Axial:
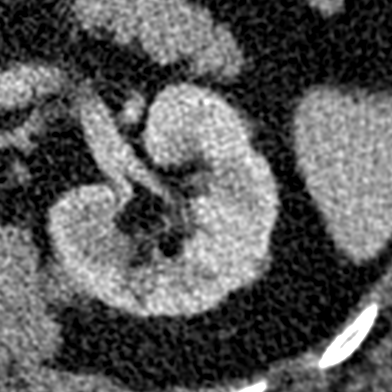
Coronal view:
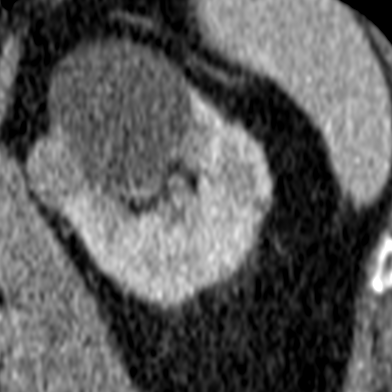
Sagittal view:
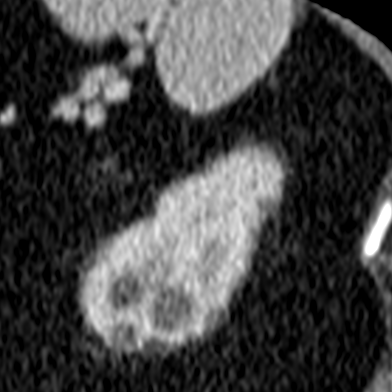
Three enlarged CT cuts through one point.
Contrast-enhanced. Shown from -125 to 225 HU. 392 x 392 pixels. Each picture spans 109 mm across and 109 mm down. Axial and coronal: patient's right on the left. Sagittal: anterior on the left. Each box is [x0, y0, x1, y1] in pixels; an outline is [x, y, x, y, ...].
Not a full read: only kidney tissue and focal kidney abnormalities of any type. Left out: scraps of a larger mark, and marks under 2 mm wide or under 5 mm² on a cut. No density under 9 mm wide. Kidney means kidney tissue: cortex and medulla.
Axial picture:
Left kidney tissue: outline [169, 88, 199, 88, 200, 90, 217, 93, 224, 102, 232, 105, 244, 117, 244, 122, 250, 129, 250, 140, 258, 148, 264, 157, 264, 162, 269, 164, 272, 170, 275, 193, 278, 196, 278, 216, 275, 219, 275, 230, 272, 233, 272, 255, 263, 254, 257, 257, 252, 264, 253, 269, 261, 275, 257, 282, 246, 287, 237, 288, 235, 293, 218, 307, 201, 310, 198, 313, 154, 316, 149, 313, 133, 313, 129, 310, 121, 310, 118, 307, 110, 307, 104, 304, 101, 299, 89, 295, 87, 292, 89, 284, 73, 268, 68, 268, 65, 265, 52, 265, 55, 247, 53, 245, 53, 235, 47, 230, 47, 218, 52, 216, 53, 206, 58, 199, 67, 192, 73, 189, 87, 189, 92, 183, 104, 183, 108, 189, 114, 189, 120, 195, 123, 213, 118, 222, 120, 229, 131, 237, 136, 262, 161, 256, 172, 259, 182, 254, 182, 249, 188, 243, 188, 238, 196, 232, 196, 216, 193, 206, 199, 195, 205, 191, 205, 170, 194, 158, 190, 158, 185, 164, 160, 166, 154, 163, 154, 160, 148, 155, 146, 146, 148, 110, 154, 105, 157, 94].
| Finding and side | Description | Size on this cut | Attenuation | Position |
|---|---|---|---|---|
| focal abnormality, left kidney | only its edge is cut here | - | - | outline [48, 265, 66, 265, 69, 268, 74, 268, 78, 271, 81, 277, 89, 283, 89, 290, 86, 295, 74, 296, 72, 301, 66, 304, 53, 304, 47, 301, 39, 293, 39, 277, 42, 271] |
| focal abnormality, left kidney | posterolateral part | 0.6 x 0.5 cm | - | [250, 252, 274, 275] |
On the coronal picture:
Left kidney tissue: outline [189, 88, 195, 89, 220, 114, 259, 145, 267, 169, 272, 175, 272, 199, 258, 201, 254, 204, 253, 209, 263, 213, 263, 222, 259, 231, 258, 242, 243, 265, 221, 281, 192, 297, 181, 302, 164, 302, 132, 291, 99, 266, 80, 237, 73, 232, 61, 209, 76, 203, 72, 198, 82, 191, 86, 180, 93, 180, 116, 206, 124, 206, 128, 202, 132, 191, 147, 190, 157, 185, 169, 183, 171, 165, 179, 144, 194, 127].
| Finding and side | Description | Size on this cut | Attenuation | Position |
|---|---|---|---|---|
| focal abnormality, left kidney | medial upper pole | 5.3 x 4.5 cm | - | outline [93, 39, 133, 39, 155, 50, 170, 65, 181, 72, 193, 107, 194, 128, 179, 145, 170, 170, 170, 183, 158, 185, 148, 190, 133, 191, 125, 206, 115, 206, 92, 180, 87, 180, 82, 192, 72, 199, 76, 202, 75, 205, 63, 208, 46, 207, 41, 204, 28, 177, 27, 156, 40, 138, 56, 136, 60, 133, 59, 123, 53, 117, 50, 106, 49, 89, 53, 74, 67, 55] |
| focal abnormality, left kidney | lateral part | 0.5 x 0.4 cm | - | [251, 199, 273, 214] |
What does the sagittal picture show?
Left kidney tissue: outline [237, 157, 264, 157, 269, 159, 279, 176, 279, 189, 278, 199, 259, 201, 255, 204, 255, 208, 259, 212, 268, 214, 267, 220, 259, 228, 247, 269, 237, 290, 224, 305, 213, 304, 204, 309, 202, 311, 201, 331, 181, 346, 151, 352, 140, 358, 125, 357, 124, 353, 133, 344, 135, 333, 123, 325, 117, 326, 114, 329, 113, 345, 112, 347, 107, 346, 97, 335, 91, 323, 85, 297, 85, 284, 94, 261, 118, 234, 150, 217, 163, 199, 179, 186, 196, 175].
| Finding and side | Description | Size on this cut | Attenuation | Position |
|---|---|---|---|---|
| focal abnormality, left kidney | - | 1.2 x 0.9 cm | - | outline [126, 271, 133, 272, 138, 277, 141, 283, 141, 291, 139, 294, 138, 302, 133, 309, 124, 313, 116, 313, 110, 308, 109, 289, 115, 278, 121, 273] |
| focal abnormality, left kidney | - | 0.8 x 0.7 cm | - | outline [117, 325, 126, 325, 130, 327, 136, 333, 133, 340, 132, 347, 127, 351, 123, 352, 118, 351, 115, 348, 112, 342, 111, 339, 113, 330, 114, 327] |
| focal abnormality, left kidney | only its edge is cut here | - | - | outline [174, 283, 184, 285, 197, 300, 197, 307, 193, 312, 191, 324, 187, 330, 183, 331, 156, 330, 147, 318, 147, 305, 163, 288] |
| focal abnormality, left kidney | - | 0.8 x 0.8 cm | - | outline [211, 304, 219, 305, 225, 311, 227, 315, 227, 324, 223, 328, 210, 332, 202, 324, 202, 314, 201, 311] |
| focal abnormality, left kidney | posterior upper pole | 0.6 x 0.4 cm | - | [253, 199, 278, 214] |
Axial [250, 252, 274, 275], coronal [251, 199, 273, 214] and sagittal [253, 199, 278, 214] show the same focal abnormality: left kidney, posterolateral upper pole, 6 x 6 x 3 mm (transverse x AP x craniocaudal).